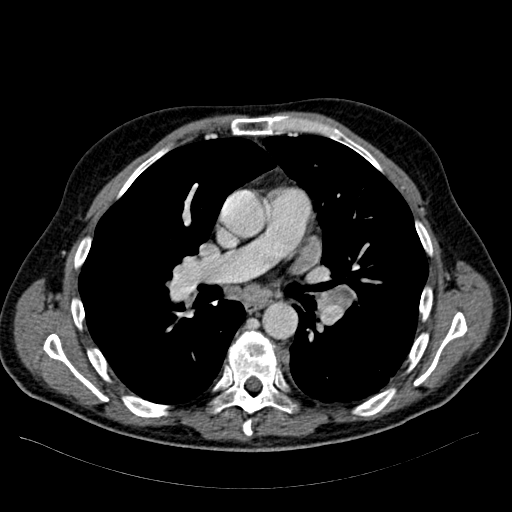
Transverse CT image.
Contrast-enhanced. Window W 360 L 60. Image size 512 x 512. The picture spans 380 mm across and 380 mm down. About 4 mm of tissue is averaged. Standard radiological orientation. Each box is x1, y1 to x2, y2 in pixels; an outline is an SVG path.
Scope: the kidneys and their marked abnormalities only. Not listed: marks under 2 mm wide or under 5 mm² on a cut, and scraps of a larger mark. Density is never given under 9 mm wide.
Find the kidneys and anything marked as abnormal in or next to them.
This slice is about 15 cm above the level of the kidneys and shows no kidney.